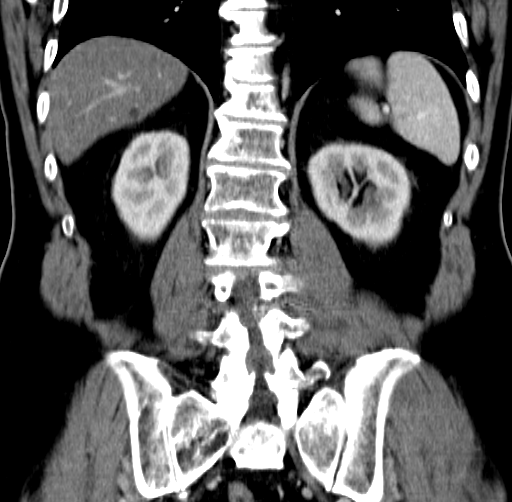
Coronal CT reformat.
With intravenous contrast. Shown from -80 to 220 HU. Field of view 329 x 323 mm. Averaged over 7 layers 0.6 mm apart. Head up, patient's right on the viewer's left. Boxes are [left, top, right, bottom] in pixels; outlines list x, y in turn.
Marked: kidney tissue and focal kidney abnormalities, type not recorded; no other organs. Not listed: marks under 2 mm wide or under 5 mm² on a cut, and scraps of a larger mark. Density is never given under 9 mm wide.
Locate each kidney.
Right kidney tissue: outline [154, 128, 165, 128, 185, 138, 189, 153, 189, 179, 187, 190, 184, 193, 185, 198, 179, 201, 164, 232, 154, 238, 141, 238, 134, 236, 130, 233, 127, 230, 124, 221, 121, 219, 120, 210, 116, 200, 114, 199, 113, 182, 115, 175, 119, 169, 122, 154, 132, 139, 144, 131, 150, 131]. Left kidney tissue: outline [333, 142, 357, 142, 380, 149, 386, 154, 389, 154, 394, 161, 398, 161, 405, 173, 409, 183, 410, 199, 407, 206, 402, 212, 397, 233, 381, 243, 365, 241, 354, 237, 350, 233, 328, 219, 322, 213, 316, 203, 316, 198, 310, 180, 308, 162, 312, 156, 318, 154, 321, 151, 324, 145].
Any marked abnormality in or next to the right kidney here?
No. The right kidney shows no marked focal abnormality here.
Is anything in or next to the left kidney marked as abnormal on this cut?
No. The left kidney shows no marked focal abnormality here.